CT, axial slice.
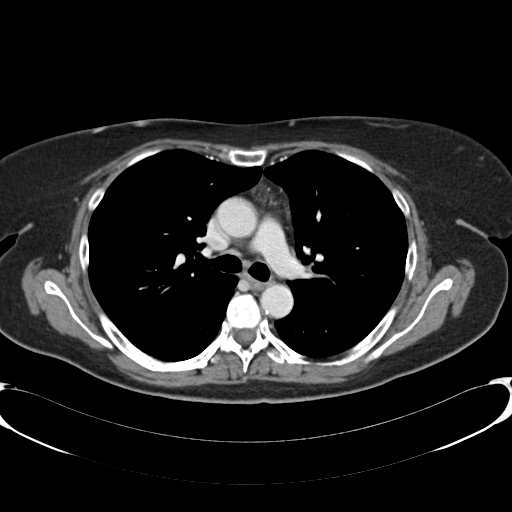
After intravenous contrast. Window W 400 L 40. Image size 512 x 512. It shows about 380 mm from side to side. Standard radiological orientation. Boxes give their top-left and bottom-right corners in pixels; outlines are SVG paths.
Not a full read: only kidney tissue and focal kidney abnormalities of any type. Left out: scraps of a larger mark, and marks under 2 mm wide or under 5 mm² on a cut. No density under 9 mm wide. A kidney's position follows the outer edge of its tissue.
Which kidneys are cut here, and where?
No kidney is on this slice, which lies roughly 17 cm above the level of the kidney.
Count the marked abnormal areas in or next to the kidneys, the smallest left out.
None.